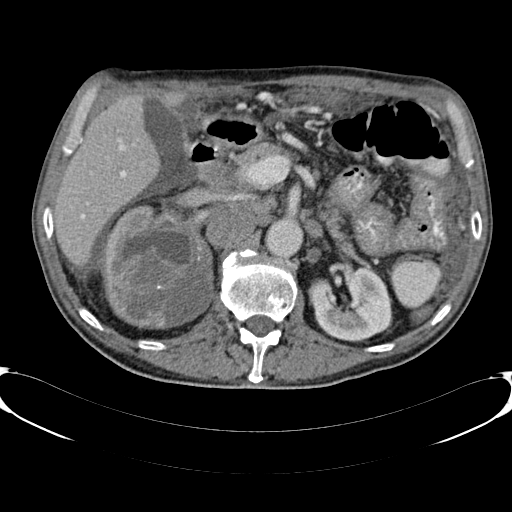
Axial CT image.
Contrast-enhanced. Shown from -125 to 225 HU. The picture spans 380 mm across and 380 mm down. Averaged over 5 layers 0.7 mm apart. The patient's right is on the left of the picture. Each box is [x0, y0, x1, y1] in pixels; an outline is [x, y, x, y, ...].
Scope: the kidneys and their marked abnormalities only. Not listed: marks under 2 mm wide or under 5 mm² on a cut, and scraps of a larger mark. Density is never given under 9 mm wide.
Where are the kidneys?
Right kidney tissue: in three parts, outline [138, 206, 150, 206, 154, 214, 152, 216, 154, 221, 152, 223, 148, 236, 142, 240, 134, 241, 130, 245, 131, 247, 136, 246, 138, 248, 143, 248, 146, 251, 139, 252, 127, 257, 120, 265, 118, 277, 119, 292, 126, 310, 132, 316, 137, 319, 145, 321, 158, 318, 163, 325, 172, 326, 166, 329, 141, 328, 130, 324, 112, 310, 106, 298, 106, 285, 104, 284, 103, 272, 100, 263, 102, 246, 105, 243, 110, 231, 115, 227, 120, 218, 130, 209], outline [177, 219, 182, 221, 193, 233, 197, 233, 199, 235, 198, 236, 199, 238, 197, 239, 198, 239, 194, 245, 192, 245, 189, 239, 189, 235, 174, 224, 174, 221] and [172, 301, 210, 328]. Left kidney tissue: outline [360, 268, 371, 269, 383, 280, 385, 286, 387, 287, 389, 298, 391, 299, 391, 325, 383, 333, 376, 334, 373, 337, 367, 338, 364, 341, 348, 341, 331, 337, 319, 326, 317, 319, 315, 318, 314, 308, 311, 305, 309, 293, 311, 284, 314, 280, 326, 279, 330, 284, 331, 293, 334, 295, 335, 305, 343, 311, 352, 310, 353, 309, 351, 303, 353, 302, 353, 299, 348, 287, 346, 286, 346, 276, 350, 272, 356, 271], cut through its middle third.
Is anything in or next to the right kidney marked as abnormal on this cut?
Yes. Abnormality of the right kidney, 78 x 64 mm, outline [199, 239, 207, 243, 212, 253, 212, 264, 214, 274, 211, 281, 211, 296, 208, 302, 194, 314, 174, 325, 162, 325, 157, 318, 146, 321, 136, 319, 131, 316, 126, 311, 119, 293, 118, 276, 121, 262, 126, 257, 138, 252, 155, 250, 160, 252, 173, 262, 184, 263, 190, 258, 191, 249, 194, 243]; attenuation near 35 HU.
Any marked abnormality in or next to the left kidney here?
No. The left kidney shows no marked abnormality here.